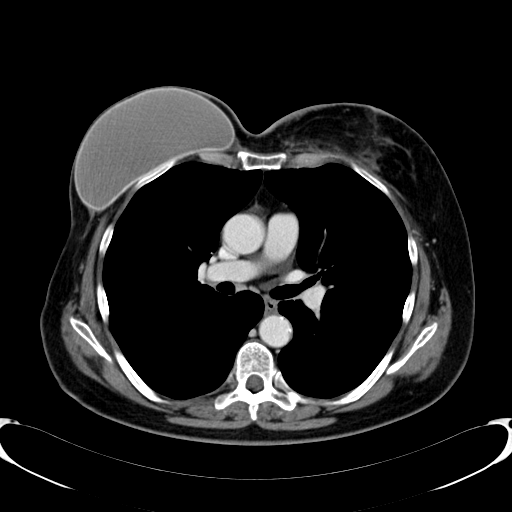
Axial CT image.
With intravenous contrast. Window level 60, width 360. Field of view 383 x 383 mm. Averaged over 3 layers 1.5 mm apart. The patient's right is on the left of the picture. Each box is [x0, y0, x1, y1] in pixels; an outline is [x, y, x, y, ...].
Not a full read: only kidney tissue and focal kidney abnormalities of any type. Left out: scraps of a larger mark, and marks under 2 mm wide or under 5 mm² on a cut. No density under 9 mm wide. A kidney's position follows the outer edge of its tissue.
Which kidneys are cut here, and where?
This slice is roughly 15 cm above the level of the kidneys and shows no kidney.
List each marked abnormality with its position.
None.